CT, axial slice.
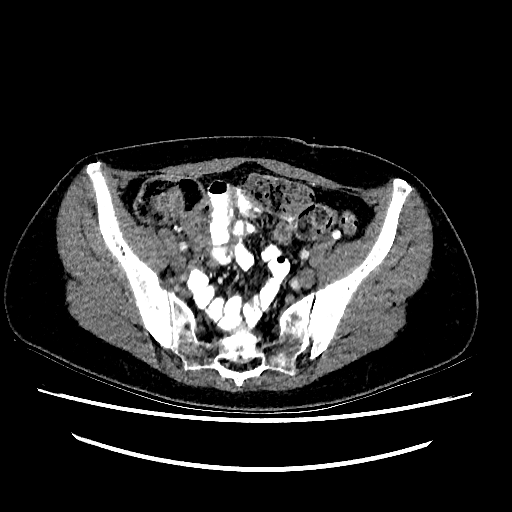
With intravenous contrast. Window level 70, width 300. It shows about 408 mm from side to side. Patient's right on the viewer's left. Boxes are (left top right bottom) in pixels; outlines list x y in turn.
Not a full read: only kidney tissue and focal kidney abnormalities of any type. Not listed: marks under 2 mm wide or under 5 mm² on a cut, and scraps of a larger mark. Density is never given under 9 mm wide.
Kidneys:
The slice lies below the level of the kidneys, by roughly 11 cm; no kidney tissue is cut.